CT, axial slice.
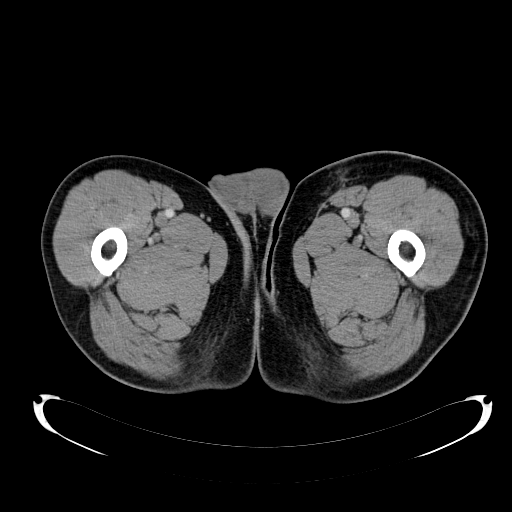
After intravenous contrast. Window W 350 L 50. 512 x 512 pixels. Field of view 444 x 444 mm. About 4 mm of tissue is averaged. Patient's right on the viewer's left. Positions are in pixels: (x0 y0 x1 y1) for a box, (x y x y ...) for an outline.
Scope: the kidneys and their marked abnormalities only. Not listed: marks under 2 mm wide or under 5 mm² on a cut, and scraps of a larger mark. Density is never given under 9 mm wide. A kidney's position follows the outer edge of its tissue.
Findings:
This slice is about 28 cm below the level of the kidneys and shows no kidney.